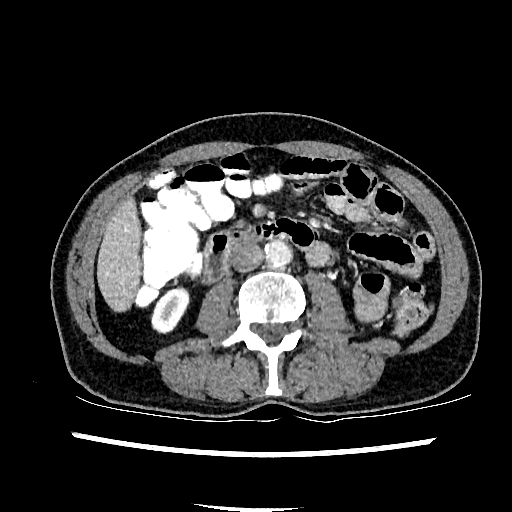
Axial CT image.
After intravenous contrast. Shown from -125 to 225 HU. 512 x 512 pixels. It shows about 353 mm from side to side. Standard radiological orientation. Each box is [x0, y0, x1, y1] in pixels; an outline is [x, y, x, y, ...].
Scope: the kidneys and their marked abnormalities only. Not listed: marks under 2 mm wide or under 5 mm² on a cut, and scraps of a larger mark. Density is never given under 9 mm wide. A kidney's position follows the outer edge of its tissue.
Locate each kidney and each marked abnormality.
Right kidney tissue: outline [177, 287, 184, 287, 185, 289, 189, 290, 189, 305, 187, 306, 186, 310, 181, 316, 180, 321, 170, 332, 158, 332, 152, 325, 152, 313, 154, 312, 155, 306, 165, 293, 169, 292, 170, 290, 176, 289], cut through its lower third. The left kidney is not seen on this cut.
The right kidney shows no marked focal abnormality here.